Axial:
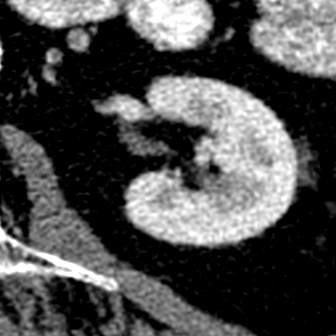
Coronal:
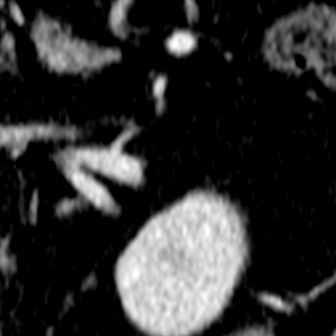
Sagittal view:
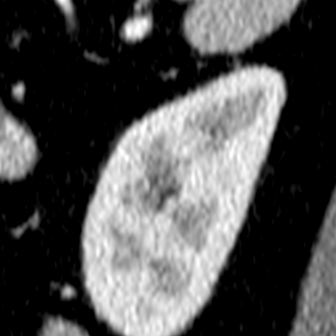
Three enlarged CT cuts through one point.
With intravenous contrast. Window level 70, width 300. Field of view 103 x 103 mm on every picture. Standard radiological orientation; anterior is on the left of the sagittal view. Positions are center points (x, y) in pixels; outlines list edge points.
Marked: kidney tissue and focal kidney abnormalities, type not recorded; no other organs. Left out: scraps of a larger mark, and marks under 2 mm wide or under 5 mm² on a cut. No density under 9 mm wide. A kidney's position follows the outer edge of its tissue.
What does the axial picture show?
Left kidney tissue: outline (165, 78) (206, 78) (210, 81) (222, 81) (228, 84) (229, 88) (238, 89) (246, 94) (251, 94) (256, 99) (261, 99) (273, 113) (273, 116) (283, 123) (286, 134) (291, 137) (292, 145) (297, 148) (297, 186) (294, 189) (294, 199) (291, 207) (284, 212) (280, 221) (275, 221) (262, 234) (238, 242) (219, 242) (213, 248) (195, 248) (189, 242) (170, 242) (159, 237) (154, 237) (146, 229) (141, 229) (127, 215) (124, 207) (124, 195) (127, 185) (141, 176) (149, 176) (152, 171) (169, 171) (171, 176) (176, 176) (188, 187) (202, 187) (220, 177) (220, 170) (215, 168) (210, 156) (215, 146) (214, 140) (202, 126) (192, 126) (189, 123) (184, 123) (179, 118) (158, 118) (151, 111) (148, 105) (148, 93) (151, 89) (151, 84), cut through its middle third.
The left kidney shows no marked lesion here.
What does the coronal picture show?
Left kidney tissue: outline (196, 194) (210, 194) (222, 200) (233, 210) (241, 225) (243, 253) (236, 281) (222, 311) (202, 329) (187, 335) (151, 335) (138, 326) (125, 309) (119, 287) (118, 266) (127, 244) (134, 239) (144, 224) (154, 215) (181, 202) (187, 196).
No focal abnormality is marked in the left kidney on this image.
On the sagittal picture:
Left kidney tissue: outline (238, 67) (268, 67) (273, 69) (284, 81) (285, 99) (280, 108) (277, 128) (272, 133) (269, 141) (269, 149) (264, 167) (256, 179) (248, 211) (243, 216) (234, 246) (229, 251) (224, 266) (216, 275) (211, 294) (205, 305) (177, 335) (121, 335) (99, 316) (91, 301) (87, 285) (83, 278) (83, 227) (87, 220) (99, 177) (112, 153) (113, 147) (119, 143) (126, 130) (140, 117) (148, 115) (154, 108) (164, 106) (197, 87) (205, 86) (214, 78) (222, 77).
No lesion is recorded in the left kidney on this cut.